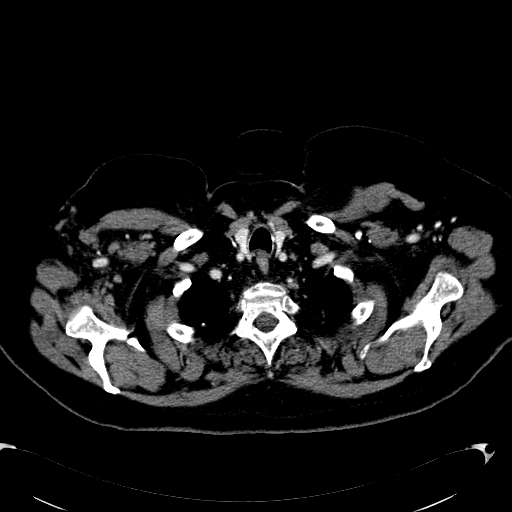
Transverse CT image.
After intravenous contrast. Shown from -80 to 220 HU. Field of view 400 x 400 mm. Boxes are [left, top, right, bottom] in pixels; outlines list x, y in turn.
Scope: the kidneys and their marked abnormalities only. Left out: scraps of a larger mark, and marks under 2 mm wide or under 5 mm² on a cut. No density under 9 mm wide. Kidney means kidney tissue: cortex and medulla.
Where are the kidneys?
No kidney is on this slice, which lies roughly 24 cm above the level of the kidneys.
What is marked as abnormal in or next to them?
None.